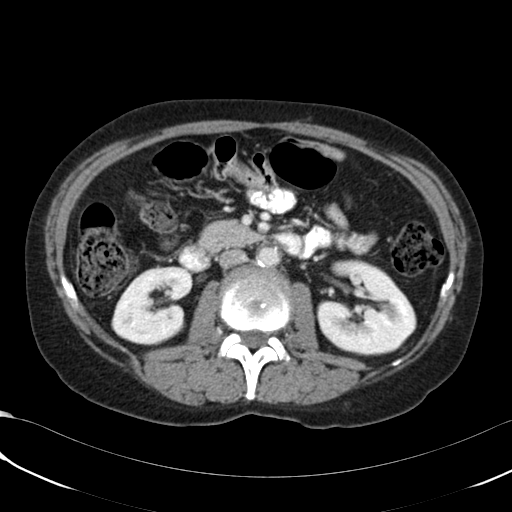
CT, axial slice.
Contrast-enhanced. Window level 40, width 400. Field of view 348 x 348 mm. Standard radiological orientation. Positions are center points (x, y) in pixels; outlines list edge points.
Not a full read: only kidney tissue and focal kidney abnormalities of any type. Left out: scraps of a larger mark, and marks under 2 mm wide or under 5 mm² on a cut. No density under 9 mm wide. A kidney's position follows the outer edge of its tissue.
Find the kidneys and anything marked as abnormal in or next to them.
Right kidney tissue: outline (168, 267) (178, 267) (190, 274) (192, 278) (191, 290) (187, 295) (180, 299) (169, 300) (166, 290) (170, 290) (168, 294) (170, 294) (170, 298) (170, 288) (156, 288) (151, 293) (148, 294) (147, 309) (152, 313) (160, 309) (168, 309) (169, 307) (175, 305) (181, 310) (183, 308) (184, 323) (181, 329) (171, 338) (155, 344) (140, 344) (118, 335) (113, 329) (113, 316) (115, 313) (117, 303) (123, 293) (141, 273) (149, 269). Left kidney tissue: outline (344, 262) (360, 262) (386, 274) (397, 286) (410, 304) (416, 319) (415, 329) (395, 349) (384, 353) (357, 353) (339, 347) (330, 340) (322, 331) (320, 324) (318, 322) (318, 310) (323, 302) (335, 302) (346, 306) (349, 310) (348, 311) (350, 320) (356, 323) (359, 323) (364, 319) (365, 310) (378, 311) (381, 309) (381, 305) (387, 303) (385, 303) (387, 301) (385, 300) (375, 300) (371, 298) (365, 291) (363, 281) (358, 276) (351, 274) (337, 274) (334, 271) (334, 265) (336, 263), at the level of its middle third.
No abnormality is recorded in either kidney on this cut.